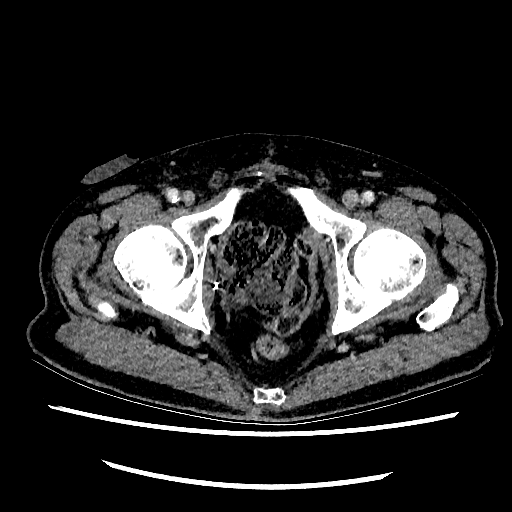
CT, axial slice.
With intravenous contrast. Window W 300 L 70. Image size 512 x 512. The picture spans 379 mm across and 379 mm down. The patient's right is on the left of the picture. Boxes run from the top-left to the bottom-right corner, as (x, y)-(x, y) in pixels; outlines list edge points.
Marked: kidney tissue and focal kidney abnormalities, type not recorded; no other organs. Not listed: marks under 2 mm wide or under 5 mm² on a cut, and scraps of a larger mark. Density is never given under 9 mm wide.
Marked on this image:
This slice is about 18 cm below the level of the kidneys and shows no kidney.